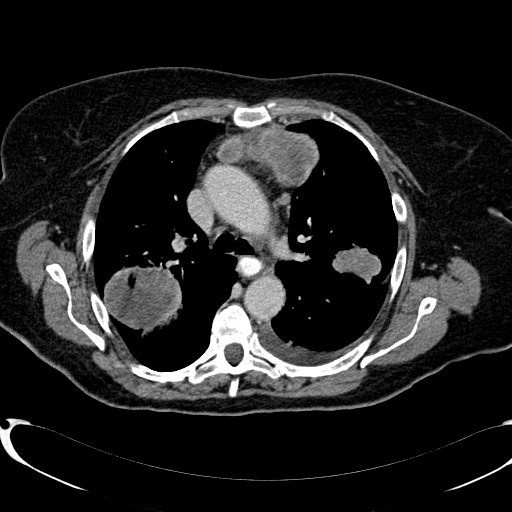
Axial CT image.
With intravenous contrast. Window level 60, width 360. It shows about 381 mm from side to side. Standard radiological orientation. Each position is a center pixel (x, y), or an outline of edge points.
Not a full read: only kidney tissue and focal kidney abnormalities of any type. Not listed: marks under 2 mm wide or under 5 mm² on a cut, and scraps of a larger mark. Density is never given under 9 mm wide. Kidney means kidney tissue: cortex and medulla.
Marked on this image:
This slice is about 16 cm above the level of the kidneys and shows no kidney.